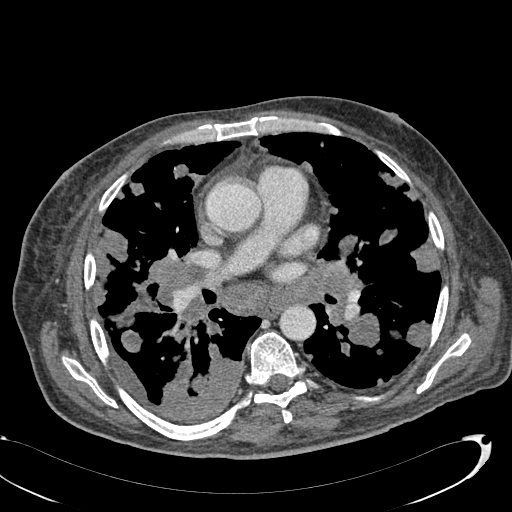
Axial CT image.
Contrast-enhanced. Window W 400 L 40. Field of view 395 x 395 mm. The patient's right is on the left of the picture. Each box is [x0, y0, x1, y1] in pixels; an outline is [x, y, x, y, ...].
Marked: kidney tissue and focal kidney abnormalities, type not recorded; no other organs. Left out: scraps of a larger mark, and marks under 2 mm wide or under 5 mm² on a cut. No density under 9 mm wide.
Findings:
This slice is about 12 cm above the level of the kidneys and shows no kidney.